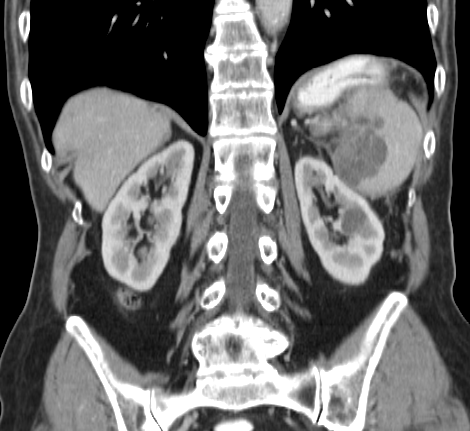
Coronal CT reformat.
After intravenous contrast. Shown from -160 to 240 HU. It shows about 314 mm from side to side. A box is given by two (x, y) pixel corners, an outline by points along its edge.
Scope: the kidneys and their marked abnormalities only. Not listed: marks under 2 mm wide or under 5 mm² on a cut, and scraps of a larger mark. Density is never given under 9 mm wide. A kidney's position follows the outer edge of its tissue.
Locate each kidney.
Right kidney tissue: (99, 138)-(196, 294). Left kidney (293, 153)-(387, 287).
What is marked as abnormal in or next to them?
- Focal abnormality of the left kidney, lateral mid portion, 19 by 16 mm, outline (350, 208) (358, 208) (365, 211) (366, 213) (366, 220) (357, 229) (356, 233) (347, 233) (342, 229) (342, 214) (345, 210); about 20 HU inside, lower than the kidney tissue beside it (about 95 HU).
No focal abnormality is recorded in the right kidney on this cut.